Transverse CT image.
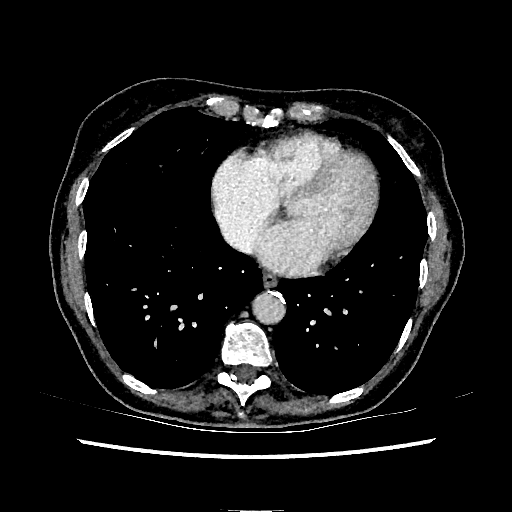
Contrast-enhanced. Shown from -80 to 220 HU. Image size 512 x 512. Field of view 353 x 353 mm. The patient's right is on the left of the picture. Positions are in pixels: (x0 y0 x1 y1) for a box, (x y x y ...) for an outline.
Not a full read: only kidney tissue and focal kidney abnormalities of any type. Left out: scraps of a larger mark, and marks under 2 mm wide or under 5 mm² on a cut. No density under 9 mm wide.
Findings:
This slice is roughly 8 cm above the level of the kidneys and shows no kidney.